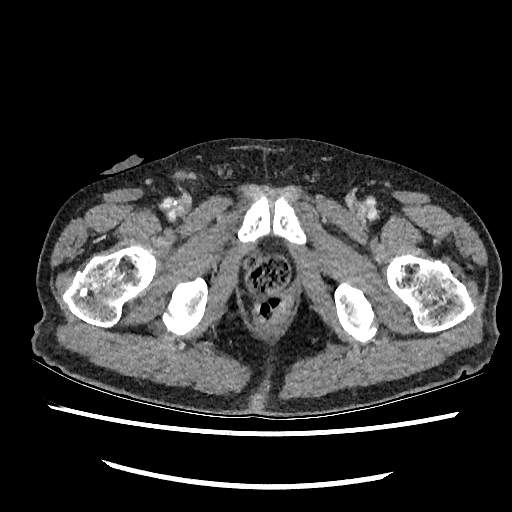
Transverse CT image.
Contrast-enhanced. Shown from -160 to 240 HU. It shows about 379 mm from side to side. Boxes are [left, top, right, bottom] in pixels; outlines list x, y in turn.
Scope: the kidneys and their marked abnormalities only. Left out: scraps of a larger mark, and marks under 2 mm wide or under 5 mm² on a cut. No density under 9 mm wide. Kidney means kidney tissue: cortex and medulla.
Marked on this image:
No kidney is on this slice, which lies roughly 21 cm below the level of the kidneys.